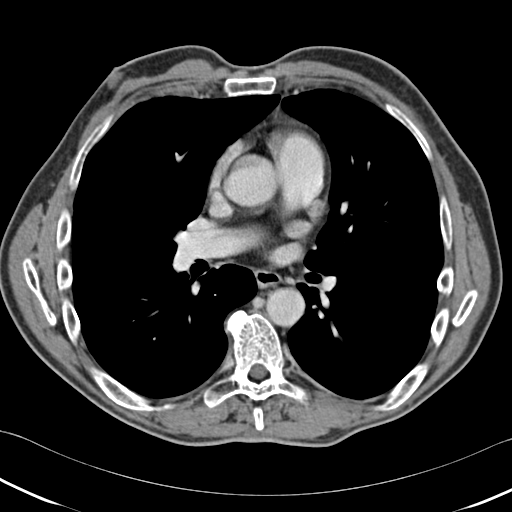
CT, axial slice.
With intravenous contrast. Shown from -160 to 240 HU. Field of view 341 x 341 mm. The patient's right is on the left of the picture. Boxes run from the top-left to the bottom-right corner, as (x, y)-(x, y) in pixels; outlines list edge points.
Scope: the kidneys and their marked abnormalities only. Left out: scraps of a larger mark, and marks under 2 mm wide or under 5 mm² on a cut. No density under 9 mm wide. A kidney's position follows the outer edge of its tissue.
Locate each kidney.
The slice lies above the level of the kidneys, by about 12 cm; no kidney tissue is cut.
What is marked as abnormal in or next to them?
None.